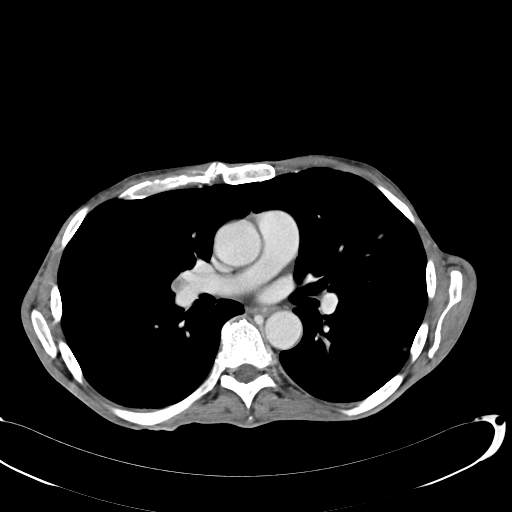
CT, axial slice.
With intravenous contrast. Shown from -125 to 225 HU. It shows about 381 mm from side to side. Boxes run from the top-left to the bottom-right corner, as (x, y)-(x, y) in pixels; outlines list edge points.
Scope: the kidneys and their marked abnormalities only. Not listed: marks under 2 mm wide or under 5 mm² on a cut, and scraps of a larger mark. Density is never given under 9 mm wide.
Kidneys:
This slice is roughly 19 cm above the level of the kidney and shows no kidney.